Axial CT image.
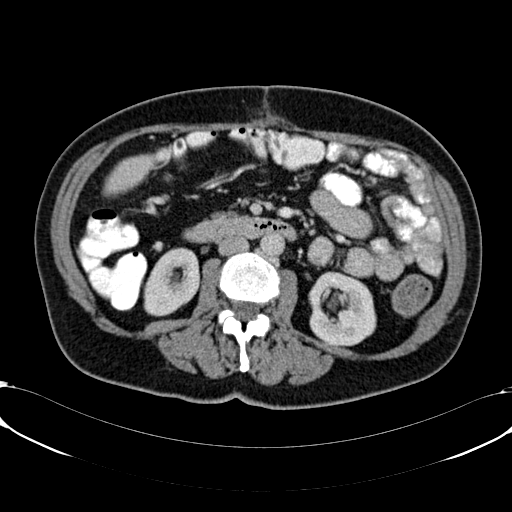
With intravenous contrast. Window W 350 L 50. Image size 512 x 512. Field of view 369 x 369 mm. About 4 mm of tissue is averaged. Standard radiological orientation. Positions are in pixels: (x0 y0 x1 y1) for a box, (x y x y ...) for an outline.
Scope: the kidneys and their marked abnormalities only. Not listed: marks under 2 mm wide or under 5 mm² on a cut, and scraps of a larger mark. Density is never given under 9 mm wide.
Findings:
The right renal parenchyma is at (142 246 202 318); the slice crosses its lower pole. Left kidney (307 270 379 348).
No focal lesion is recorded in either kidney on this cut.